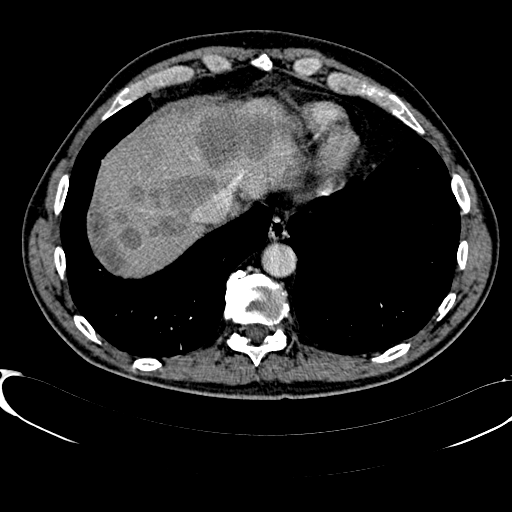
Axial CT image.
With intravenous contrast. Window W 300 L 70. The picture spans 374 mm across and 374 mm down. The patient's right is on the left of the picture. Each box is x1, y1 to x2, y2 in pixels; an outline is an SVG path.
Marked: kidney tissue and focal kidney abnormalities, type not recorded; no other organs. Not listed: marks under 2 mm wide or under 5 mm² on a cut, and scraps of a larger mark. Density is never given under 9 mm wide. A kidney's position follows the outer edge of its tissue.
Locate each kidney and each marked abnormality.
No kidney is on this slice, which lies about 4 cm above the level of the kidneys.